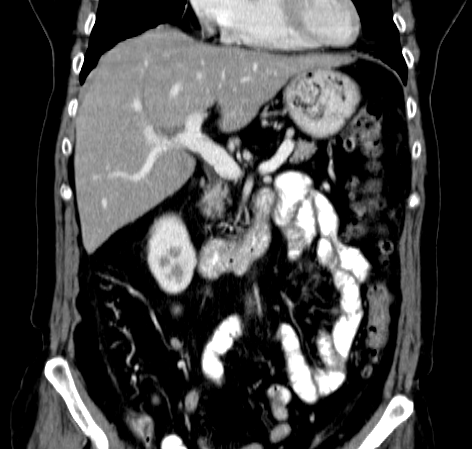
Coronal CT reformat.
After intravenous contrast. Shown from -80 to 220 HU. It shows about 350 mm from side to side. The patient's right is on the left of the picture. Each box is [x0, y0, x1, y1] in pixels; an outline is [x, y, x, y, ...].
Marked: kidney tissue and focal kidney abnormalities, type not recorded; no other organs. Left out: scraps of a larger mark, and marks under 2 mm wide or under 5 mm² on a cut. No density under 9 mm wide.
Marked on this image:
Right kidney tissue: [146, 216, 197, 295]. The left kidney is not seen on this cut.
The right kidney shows no marked lesion here.